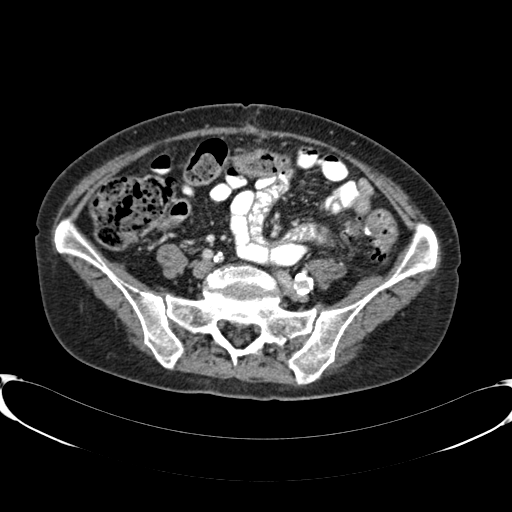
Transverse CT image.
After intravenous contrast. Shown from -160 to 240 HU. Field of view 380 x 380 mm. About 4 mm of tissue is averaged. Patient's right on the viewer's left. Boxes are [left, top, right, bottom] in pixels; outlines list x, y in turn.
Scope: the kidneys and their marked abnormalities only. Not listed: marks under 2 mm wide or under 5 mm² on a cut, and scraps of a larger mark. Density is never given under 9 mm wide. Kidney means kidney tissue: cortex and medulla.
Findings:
No kidney is on this slice, which lies less than 3 cm below the level of the kidney.